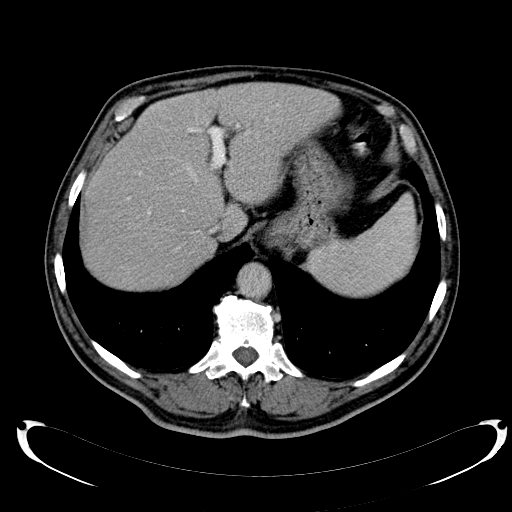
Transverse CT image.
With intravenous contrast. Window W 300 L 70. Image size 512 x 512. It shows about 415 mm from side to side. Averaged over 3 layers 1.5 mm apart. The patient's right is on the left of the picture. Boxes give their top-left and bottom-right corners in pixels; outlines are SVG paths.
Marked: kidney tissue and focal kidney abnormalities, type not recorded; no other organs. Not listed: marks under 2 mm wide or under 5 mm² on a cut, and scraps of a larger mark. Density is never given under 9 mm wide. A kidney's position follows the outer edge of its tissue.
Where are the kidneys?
No kidney is on this slice, which lies about 5 cm above the level of the kidneys.
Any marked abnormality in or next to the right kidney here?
No.
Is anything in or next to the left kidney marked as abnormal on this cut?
No.